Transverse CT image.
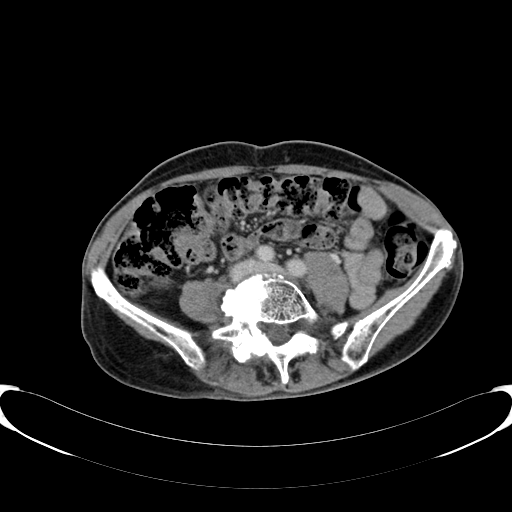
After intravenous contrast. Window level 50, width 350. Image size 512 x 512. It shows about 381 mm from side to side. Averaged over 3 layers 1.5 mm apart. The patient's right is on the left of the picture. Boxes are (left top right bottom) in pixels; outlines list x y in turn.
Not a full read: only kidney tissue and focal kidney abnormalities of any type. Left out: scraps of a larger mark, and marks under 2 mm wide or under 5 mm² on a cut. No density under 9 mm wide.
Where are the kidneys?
No kidney is on this slice, which lies less than 3 cm below the level of the kidneys.
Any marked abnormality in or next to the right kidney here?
No.
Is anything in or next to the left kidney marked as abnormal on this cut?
No.